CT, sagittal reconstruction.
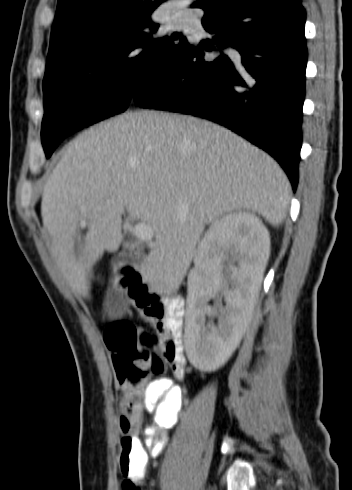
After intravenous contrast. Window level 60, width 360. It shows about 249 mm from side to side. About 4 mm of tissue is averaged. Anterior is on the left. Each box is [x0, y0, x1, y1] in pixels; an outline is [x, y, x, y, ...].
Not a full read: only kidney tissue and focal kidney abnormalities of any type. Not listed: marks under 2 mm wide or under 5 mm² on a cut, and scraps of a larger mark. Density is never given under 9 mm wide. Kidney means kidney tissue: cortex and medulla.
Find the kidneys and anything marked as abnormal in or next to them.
Right kidney tissue: outline [234, 214, 251, 215, 261, 222, 269, 232, 271, 247, 270, 258, 265, 272, 260, 296, 255, 308, 254, 317, 249, 330, 240, 341, 239, 347, 221, 368, 212, 373, 202, 373, 191, 364, 187, 354, 184, 351, 184, 325, 186, 302, 188, 300, 188, 278, 190, 275, 190, 270, 193, 266, 193, 261, 198, 246, 206, 231, 218, 220].
The right kidney shows no marked focal abnormality here.